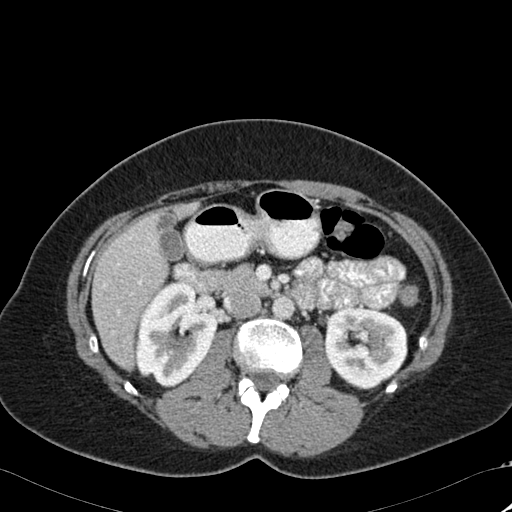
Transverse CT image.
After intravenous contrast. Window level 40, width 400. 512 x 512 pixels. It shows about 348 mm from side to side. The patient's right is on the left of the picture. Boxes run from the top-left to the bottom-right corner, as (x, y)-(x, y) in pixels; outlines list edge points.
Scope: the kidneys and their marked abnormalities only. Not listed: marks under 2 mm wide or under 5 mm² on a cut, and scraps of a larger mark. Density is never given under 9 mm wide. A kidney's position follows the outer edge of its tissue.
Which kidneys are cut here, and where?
Right kidney tissue: outline (174, 283) (186, 284) (195, 290) (198, 312) (202, 314) (204, 312) (213, 315) (217, 320) (217, 327) (209, 349) (198, 367) (178, 385) (174, 387) (166, 387) (159, 384) (153, 375) (150, 374) (143, 376) (140, 373) (137, 363) (137, 333) (140, 320) (152, 299) (163, 288). Left kidney tissue: outline (351, 309) (373, 310) (388, 315) (396, 320) (403, 327) (407, 336) (406, 359) (404, 359) (400, 367) (391, 377) (383, 380) (371, 388) (359, 388) (349, 383) (333, 366) (326, 352) (327, 330) (331, 319) (337, 313) (342, 312) (343, 310).
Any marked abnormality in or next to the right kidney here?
No. No lesion is recorded in the right kidney on this cut.
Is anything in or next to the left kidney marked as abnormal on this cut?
No. The left kidney shows no marked lesion here.